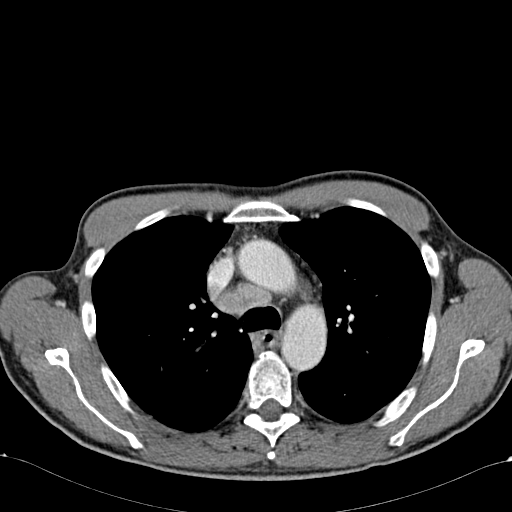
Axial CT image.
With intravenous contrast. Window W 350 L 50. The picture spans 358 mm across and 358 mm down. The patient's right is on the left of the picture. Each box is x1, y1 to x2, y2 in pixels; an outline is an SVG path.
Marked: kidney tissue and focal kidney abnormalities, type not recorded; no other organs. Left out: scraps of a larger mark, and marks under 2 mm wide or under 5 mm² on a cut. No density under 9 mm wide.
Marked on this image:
This slice is about 19 cm above the level of the kidney and shows no kidney.